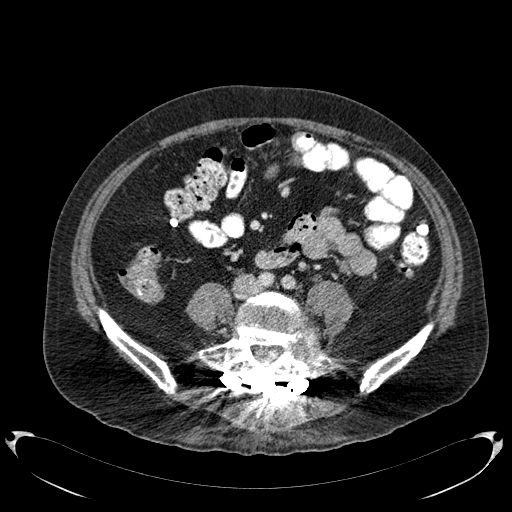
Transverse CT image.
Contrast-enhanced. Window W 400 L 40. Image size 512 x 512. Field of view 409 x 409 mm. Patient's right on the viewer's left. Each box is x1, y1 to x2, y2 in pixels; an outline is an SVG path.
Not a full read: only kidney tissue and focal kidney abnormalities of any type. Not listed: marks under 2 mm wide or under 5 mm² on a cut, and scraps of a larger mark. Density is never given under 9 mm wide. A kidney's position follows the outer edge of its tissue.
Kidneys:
This slice is about 3 cm below the level of the kidneys and shows no kidney.